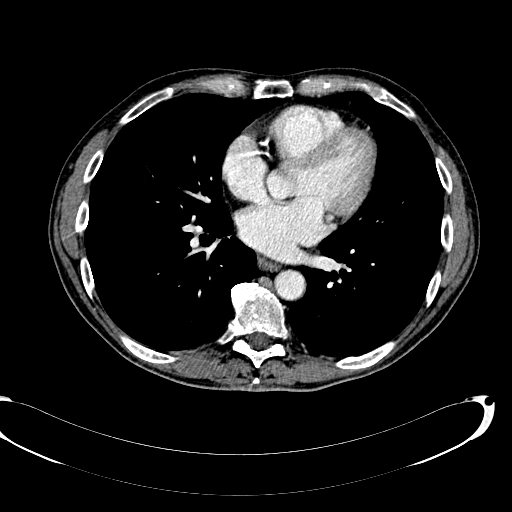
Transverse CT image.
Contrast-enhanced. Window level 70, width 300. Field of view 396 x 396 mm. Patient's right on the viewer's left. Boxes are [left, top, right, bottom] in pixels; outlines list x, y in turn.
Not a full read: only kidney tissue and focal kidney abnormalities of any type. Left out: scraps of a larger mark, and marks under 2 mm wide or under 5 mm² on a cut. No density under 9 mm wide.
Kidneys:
This slice is about 9 cm above the level of the kidney and shows no kidney.